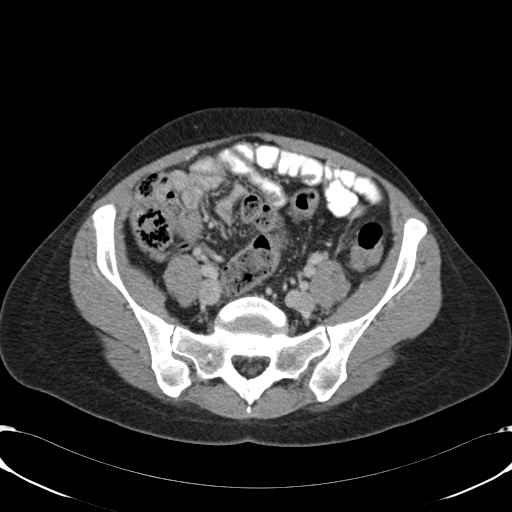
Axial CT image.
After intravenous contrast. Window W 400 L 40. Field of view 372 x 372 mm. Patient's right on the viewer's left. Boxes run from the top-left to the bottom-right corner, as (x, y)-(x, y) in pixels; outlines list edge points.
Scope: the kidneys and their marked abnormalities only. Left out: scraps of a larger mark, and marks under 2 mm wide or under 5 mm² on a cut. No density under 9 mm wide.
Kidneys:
The slice lies below the level of the kidneys, by about 6 cm; no kidney tissue is cut.